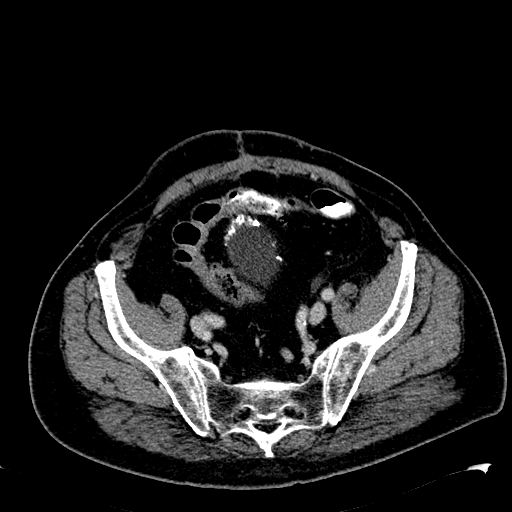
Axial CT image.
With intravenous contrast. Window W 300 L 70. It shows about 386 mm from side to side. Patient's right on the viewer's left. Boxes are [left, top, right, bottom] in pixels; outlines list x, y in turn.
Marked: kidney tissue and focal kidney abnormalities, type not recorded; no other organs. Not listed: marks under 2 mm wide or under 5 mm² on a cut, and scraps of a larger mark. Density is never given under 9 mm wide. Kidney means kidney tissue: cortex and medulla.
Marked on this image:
No kidney is on this slice, which lies about 7 cm below the level of the kidney.